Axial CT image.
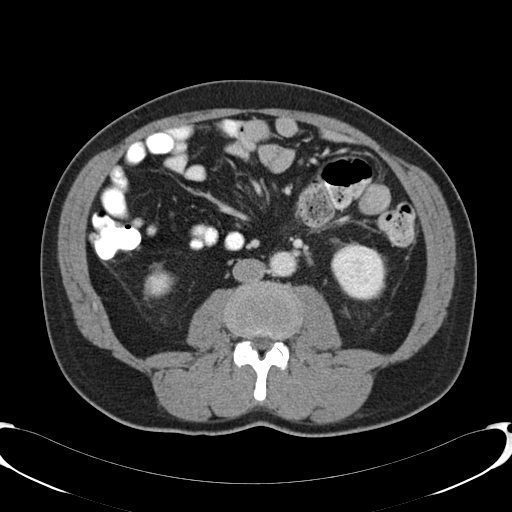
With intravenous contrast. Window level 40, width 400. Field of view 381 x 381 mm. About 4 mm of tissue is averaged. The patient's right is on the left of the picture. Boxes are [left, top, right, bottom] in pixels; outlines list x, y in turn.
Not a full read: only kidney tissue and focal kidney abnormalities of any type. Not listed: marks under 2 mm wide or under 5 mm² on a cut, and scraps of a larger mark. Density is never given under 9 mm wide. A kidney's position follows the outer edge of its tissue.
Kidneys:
Right kidney tissue: outline [159, 271, 163, 271, 164, 273, 167, 273, 171, 277, 172, 281, 171, 286, 169, 287, 167, 292, 161, 294, 155, 294, 152, 293, 152, 291, 149, 289, 148, 280, 151, 277, 151, 275, 155, 273, 158, 273], at the level of its lower third. Left kidney tissue: outline [354, 245, 362, 245, 375, 250, 379, 254, 383, 264, 384, 279, 382, 286, 376, 294, 366, 299, 355, 298, 349, 295, 339, 284, 333, 269, 333, 262, 336, 255, 341, 250]; the slice crosses its lower third.
No focal abnormality is marked in either kidney on this image.